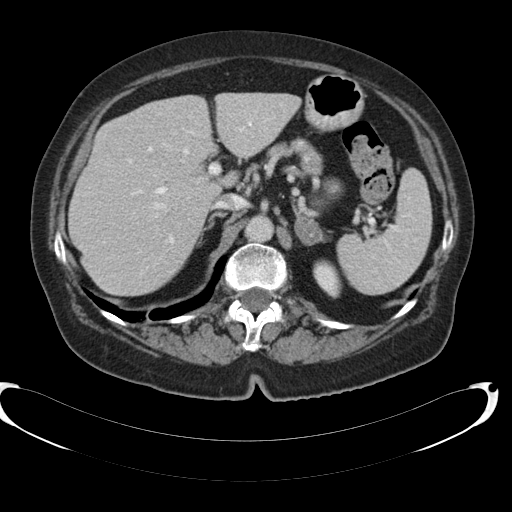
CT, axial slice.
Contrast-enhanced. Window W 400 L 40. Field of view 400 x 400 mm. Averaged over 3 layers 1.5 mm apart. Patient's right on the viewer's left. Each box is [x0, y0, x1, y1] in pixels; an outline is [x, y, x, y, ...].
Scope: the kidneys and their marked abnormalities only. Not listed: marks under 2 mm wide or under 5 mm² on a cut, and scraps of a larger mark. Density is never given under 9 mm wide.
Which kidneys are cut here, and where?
The right kidney ends at about this level. Left kidney tissue: outline [321, 262, 332, 266, 335, 273, 337, 274, 338, 279, 338, 294, 337, 296, 330, 296, 317, 283, 315, 278, 315, 266, 317, 264, 320, 264], at the level of its upper third.
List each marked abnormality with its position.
No focal abnormality is marked in the left kidney on this image.